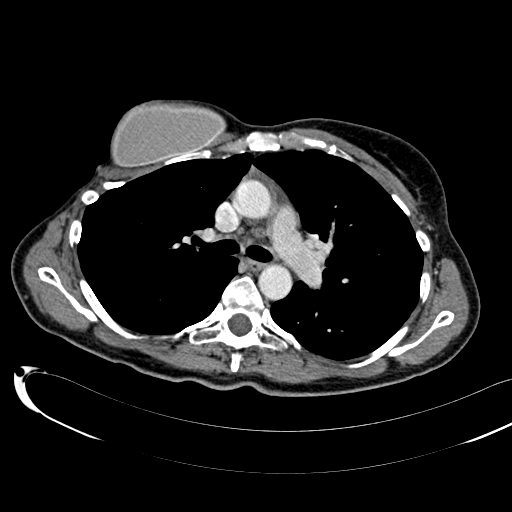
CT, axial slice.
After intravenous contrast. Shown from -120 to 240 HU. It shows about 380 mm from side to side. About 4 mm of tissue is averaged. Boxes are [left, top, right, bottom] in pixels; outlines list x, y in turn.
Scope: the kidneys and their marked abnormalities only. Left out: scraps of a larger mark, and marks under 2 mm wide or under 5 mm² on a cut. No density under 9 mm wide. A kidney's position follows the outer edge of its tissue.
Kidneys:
The slice lies above the level of the kidneys, by roughly 14 cm; no kidney tissue is cut.